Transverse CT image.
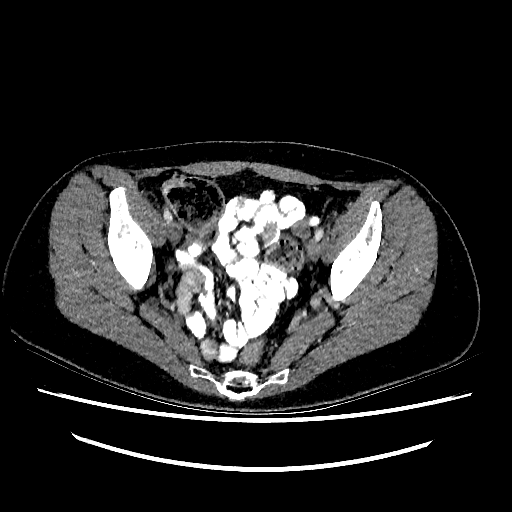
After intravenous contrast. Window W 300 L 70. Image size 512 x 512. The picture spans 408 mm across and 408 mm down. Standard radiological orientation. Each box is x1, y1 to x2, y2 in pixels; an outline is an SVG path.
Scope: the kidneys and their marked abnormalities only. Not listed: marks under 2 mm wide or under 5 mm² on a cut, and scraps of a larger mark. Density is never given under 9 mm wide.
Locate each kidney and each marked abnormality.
This slice is roughly 14 cm below the level of the kidneys and shows no kidney.